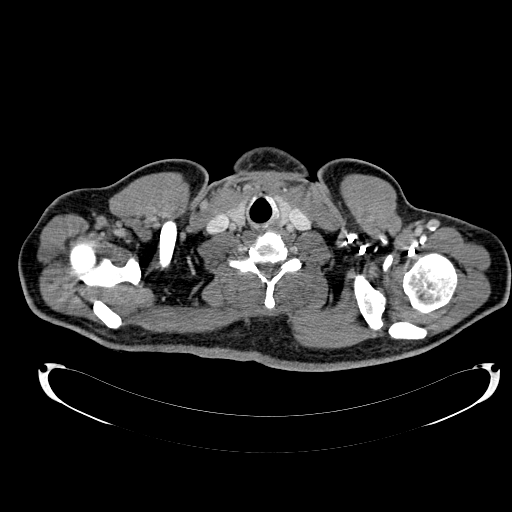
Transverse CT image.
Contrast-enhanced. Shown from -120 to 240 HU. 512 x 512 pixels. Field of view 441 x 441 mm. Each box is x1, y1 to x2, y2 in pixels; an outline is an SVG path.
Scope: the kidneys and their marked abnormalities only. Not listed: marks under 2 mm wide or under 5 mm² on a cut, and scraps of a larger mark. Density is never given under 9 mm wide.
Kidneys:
This slice is roughly 27 cm above the level of the kidneys and shows no kidney.